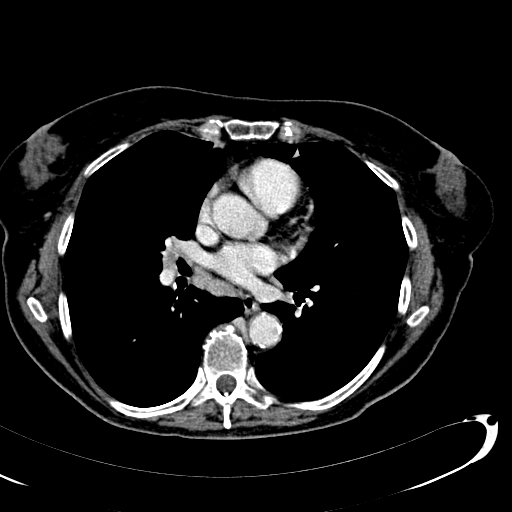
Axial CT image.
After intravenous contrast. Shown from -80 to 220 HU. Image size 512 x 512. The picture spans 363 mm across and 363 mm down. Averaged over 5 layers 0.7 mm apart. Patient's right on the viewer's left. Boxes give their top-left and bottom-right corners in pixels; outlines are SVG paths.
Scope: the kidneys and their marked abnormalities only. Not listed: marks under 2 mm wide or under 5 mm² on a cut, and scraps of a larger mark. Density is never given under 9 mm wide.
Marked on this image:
This slice is about 12 cm above the level of the kidneys and shows no kidney.